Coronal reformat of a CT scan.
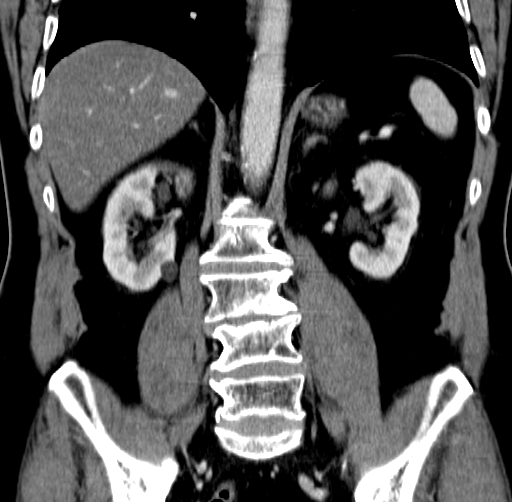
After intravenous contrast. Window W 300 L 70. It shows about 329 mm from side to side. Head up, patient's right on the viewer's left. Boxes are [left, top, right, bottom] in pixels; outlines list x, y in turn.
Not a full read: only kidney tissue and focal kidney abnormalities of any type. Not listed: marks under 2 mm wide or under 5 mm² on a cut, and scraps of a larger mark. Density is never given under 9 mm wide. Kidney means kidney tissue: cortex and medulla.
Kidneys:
Right kidney tissue: in two parts, outline [145, 166, 152, 166, 158, 171, 151, 189, 151, 203, 153, 215, 135, 215, 126, 222, 128, 239, 130, 245, 128, 248, 131, 252, 130, 255, 135, 261, 139, 263, 142, 259, 147, 256, 151, 250, 155, 248, 159, 236, 166, 231, 172, 231, 175, 234, 176, 248, 174, 254, 174, 261, 168, 261, 163, 265, 162, 277, 153, 287, 147, 290, 132, 290, 112, 277, 104, 263, 103, 251, 105, 241, 103, 238, 103, 225, 105, 222, 106, 209, 112, 197, 111, 194, 118, 188, 121, 178] and [178, 168, 193, 191]. Left kidney tissue: outline [368, 165, 396, 166, 415, 189, 420, 201, 418, 226, 410, 237, 407, 253, 399, 268, 390, 277, 385, 279, 377, 278, 359, 270, 352, 261, 350, 256, 351, 246, 354, 243, 364, 243, 366, 247, 370, 250, 380, 250, 383, 246, 383, 243, 386, 241, 385, 236, 391, 223, 400, 213, 398, 207, 390, 198, 386, 199, 383, 204, 374, 211, 369, 211, 363, 207, 364, 203, 360, 196, 359, 189, 356, 186, 356, 174, 358, 171, 362, 170, 365, 166].
- Focal lesion of the right kidney, medial lower pole, 14 by 10 mm, at [161, 260, 179, 283]; attenuation near 5 HU, close to water in density, darker than the nearby kidney tissue (about 135 HU).